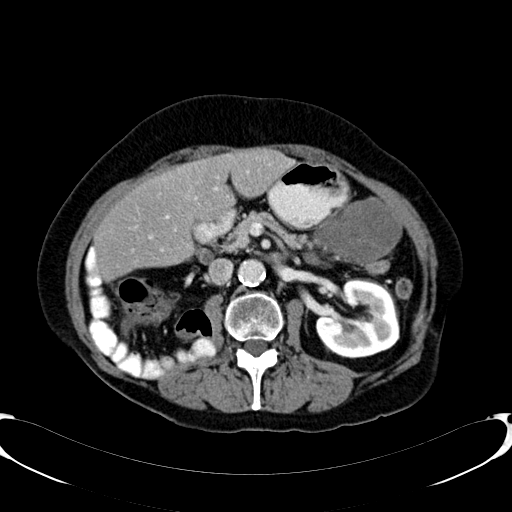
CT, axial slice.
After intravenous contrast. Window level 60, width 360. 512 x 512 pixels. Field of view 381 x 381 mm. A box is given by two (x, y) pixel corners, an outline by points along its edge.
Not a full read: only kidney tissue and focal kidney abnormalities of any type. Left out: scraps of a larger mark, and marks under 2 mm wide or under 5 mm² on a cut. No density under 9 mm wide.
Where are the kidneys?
The right renal fossa holds no kidney. Left kidney tissue: outline (352, 280) (372, 282) (373, 284) (382, 286) (390, 293) (392, 300) (394, 301) (396, 317) (398, 318) (399, 324) (398, 340) (392, 347) (385, 349) (384, 351) (375, 353) (374, 355) (362, 357) (341, 356) (338, 353) (331, 351) (318, 336) (317, 320) (320, 317) (332, 317) (338, 323) (343, 324) (346, 328) (354, 327) (356, 320) (369, 321) (371, 319) (371, 315) (368, 312) (368, 307) (366, 305) (351, 305) (349, 304) (347, 297) (345, 296) (344, 286) (348, 281), cut through its interpolar region.
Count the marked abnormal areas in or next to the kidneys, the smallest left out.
None.
No focal abnormality is marked in the left kidney on this image.